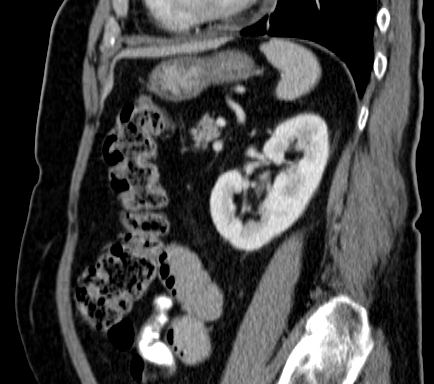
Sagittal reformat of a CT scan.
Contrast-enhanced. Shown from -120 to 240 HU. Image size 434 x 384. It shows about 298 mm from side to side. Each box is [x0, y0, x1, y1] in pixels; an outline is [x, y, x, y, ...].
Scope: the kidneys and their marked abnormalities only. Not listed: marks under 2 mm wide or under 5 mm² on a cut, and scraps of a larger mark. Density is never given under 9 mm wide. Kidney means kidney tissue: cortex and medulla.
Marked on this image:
Left kidney [208, 111, 331, 254].